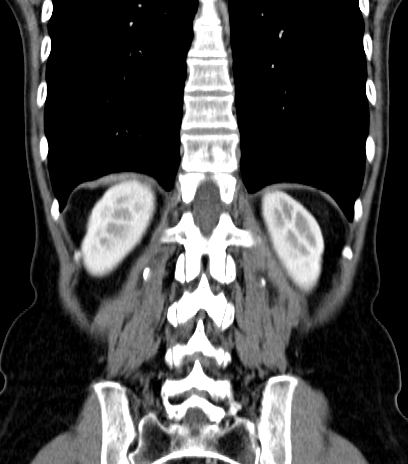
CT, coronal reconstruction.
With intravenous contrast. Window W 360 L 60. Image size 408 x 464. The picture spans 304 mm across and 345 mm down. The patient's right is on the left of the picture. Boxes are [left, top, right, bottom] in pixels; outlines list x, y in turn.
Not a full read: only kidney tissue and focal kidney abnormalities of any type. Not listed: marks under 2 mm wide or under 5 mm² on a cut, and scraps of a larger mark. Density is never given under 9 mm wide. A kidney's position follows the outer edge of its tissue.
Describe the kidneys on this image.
Right kidney tissue: outline [125, 181, 138, 181, 140, 183, 149, 185, 152, 188, 154, 193, 154, 209, 152, 217, 148, 227, 141, 238, 123, 260, 110, 272, 103, 275, 94, 275, 90, 273, 87, 269, 81, 255, 81, 247, 87, 230, 91, 212, 95, 205, 108, 190, 119, 183]. Left kidney tissue: outline [274, 190, 284, 191, 298, 201, 309, 211, 320, 226, 322, 237, 324, 240, 324, 250, 321, 258, 321, 270, 316, 284, 310, 290, 302, 290, 299, 288, 289, 276, 279, 259, 277, 253, 274, 250, 273, 244, 267, 231, 263, 217, 262, 202, 264, 194].
No abnormality is recorded in either kidney on this cut.